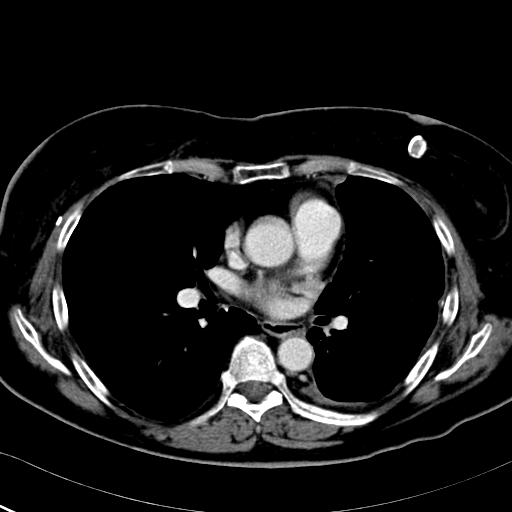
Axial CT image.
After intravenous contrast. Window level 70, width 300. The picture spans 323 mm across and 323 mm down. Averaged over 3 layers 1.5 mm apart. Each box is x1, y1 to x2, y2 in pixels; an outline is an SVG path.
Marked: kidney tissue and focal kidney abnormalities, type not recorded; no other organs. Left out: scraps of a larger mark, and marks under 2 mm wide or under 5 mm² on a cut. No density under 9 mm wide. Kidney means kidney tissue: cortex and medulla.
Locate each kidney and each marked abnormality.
This slice is about 13 cm above the level of the kidneys and shows no kidney.